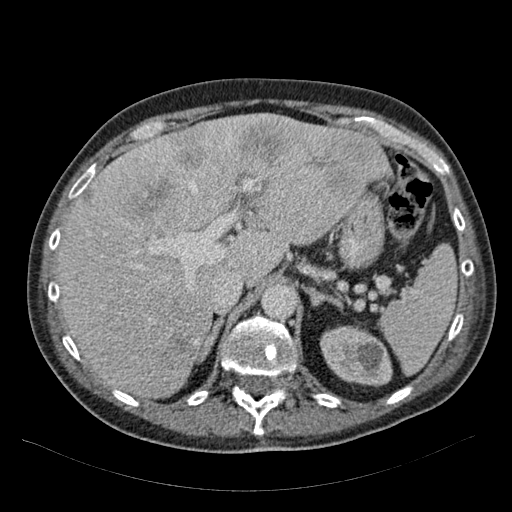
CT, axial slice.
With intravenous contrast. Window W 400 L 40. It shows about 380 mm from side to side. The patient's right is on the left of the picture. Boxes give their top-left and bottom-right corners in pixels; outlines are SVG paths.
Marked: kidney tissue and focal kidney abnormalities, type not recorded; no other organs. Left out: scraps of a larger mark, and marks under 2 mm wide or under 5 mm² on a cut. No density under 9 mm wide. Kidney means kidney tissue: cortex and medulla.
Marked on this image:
The right kidney is not seen on this cut. Left kidney tissue: x1=319 y1=324 x2=394 y2=388, at the level of its upper third.
The left kidney has an abnormality of 22 by 20 mm, lateral part, outline M366 343H376L383 350L382 360L378 367L379 369L374 373L366 372L362 365L358 361H356L358 356V354L356 352L358 347L361 345H364Z; mean about 10 HU, close to water in density, hypodense to the adjacent parenchyma (85 HU).